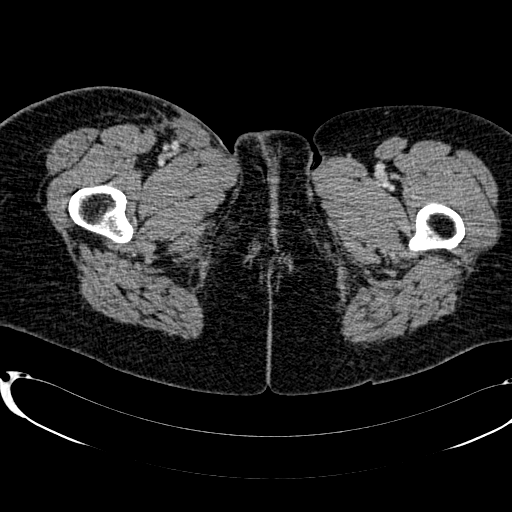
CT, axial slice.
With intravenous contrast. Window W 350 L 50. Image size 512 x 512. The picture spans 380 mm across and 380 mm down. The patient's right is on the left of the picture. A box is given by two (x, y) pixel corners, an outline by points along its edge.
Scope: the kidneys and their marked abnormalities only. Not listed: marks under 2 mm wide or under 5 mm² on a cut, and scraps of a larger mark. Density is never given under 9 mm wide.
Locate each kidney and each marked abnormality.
No kidney is on this slice, which lies about 21 cm below the level of the kidneys.